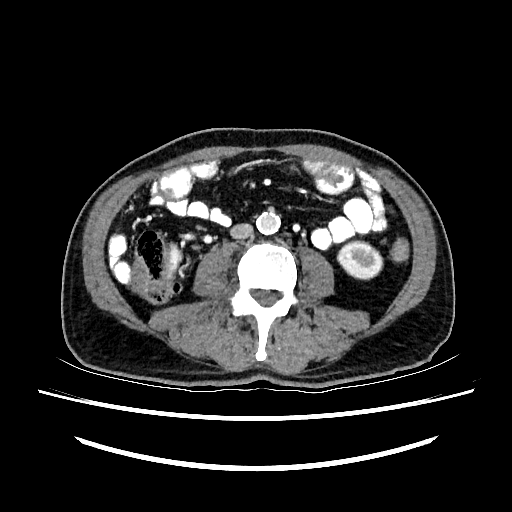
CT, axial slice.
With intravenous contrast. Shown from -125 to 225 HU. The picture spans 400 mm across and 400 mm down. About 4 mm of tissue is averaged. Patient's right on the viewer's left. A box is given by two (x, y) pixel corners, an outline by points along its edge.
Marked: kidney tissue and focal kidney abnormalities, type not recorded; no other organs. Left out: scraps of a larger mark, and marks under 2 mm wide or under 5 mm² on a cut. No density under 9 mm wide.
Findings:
The right kidney is not seen on this cut. Left kidney tissue: (335, 239)-(384, 280), cut through its lower pole.
No focal lesion is recorded in the left kidney on this cut.